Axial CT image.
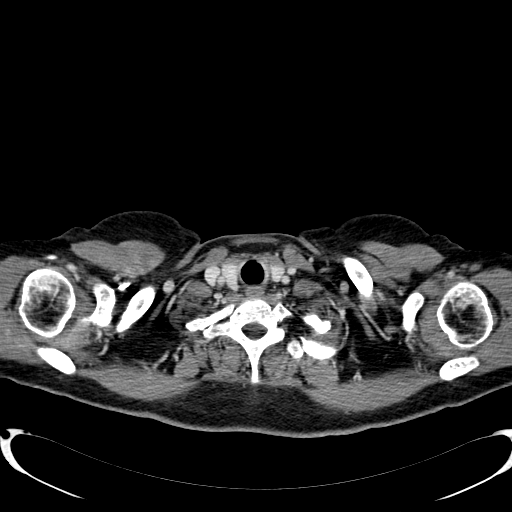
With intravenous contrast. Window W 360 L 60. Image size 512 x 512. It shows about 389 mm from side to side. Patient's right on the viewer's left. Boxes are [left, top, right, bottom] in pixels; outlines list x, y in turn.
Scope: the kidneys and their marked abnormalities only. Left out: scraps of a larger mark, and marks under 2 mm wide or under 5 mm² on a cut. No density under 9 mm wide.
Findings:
No kidney is on this slice, which lies roughly 25 cm above the level of the kidneys.